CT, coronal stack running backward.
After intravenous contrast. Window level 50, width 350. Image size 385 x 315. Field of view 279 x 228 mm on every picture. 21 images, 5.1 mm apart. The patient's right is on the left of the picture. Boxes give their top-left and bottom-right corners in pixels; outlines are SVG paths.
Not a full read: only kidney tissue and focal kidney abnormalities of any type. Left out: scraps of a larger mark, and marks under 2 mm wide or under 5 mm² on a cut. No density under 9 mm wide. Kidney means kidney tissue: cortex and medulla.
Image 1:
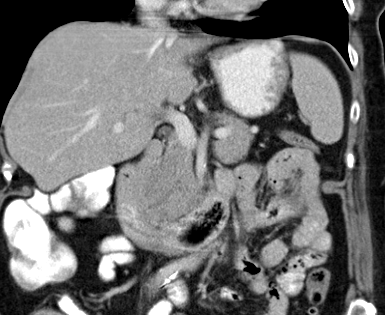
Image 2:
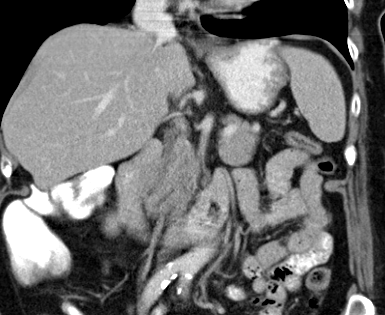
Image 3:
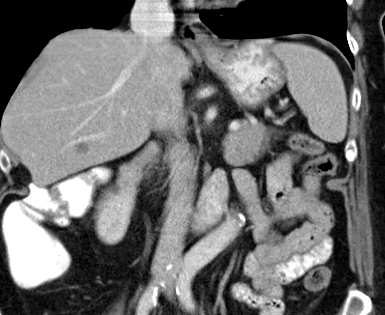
Right kidney: first seen on image 2. No focal abnormality is marked on images 1 to 3.
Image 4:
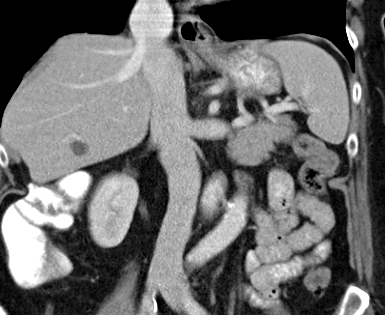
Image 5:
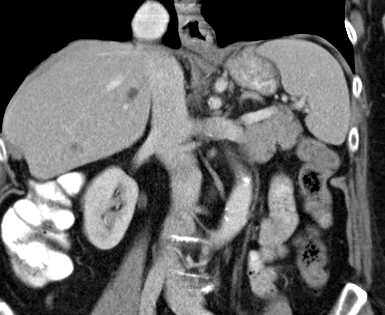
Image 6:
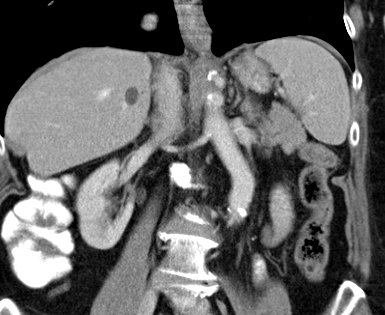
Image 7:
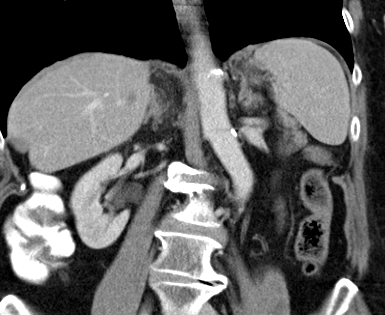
Image 4: right kidney x1=87 y1=171 x2=142 y2=250. No focal abnormality is marked on images 4 to 7.
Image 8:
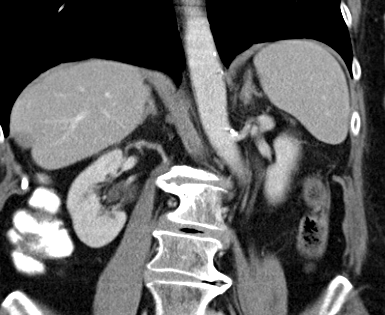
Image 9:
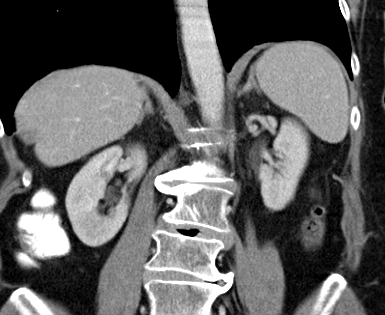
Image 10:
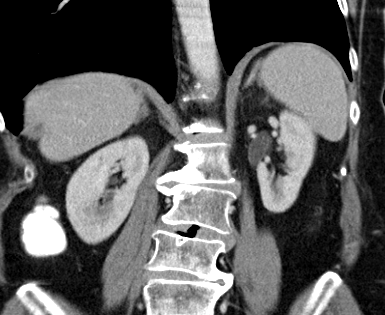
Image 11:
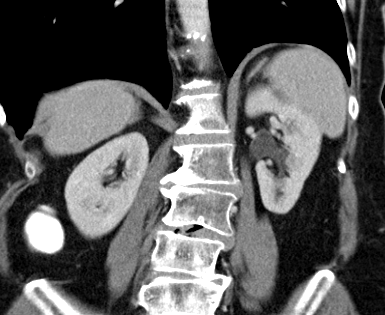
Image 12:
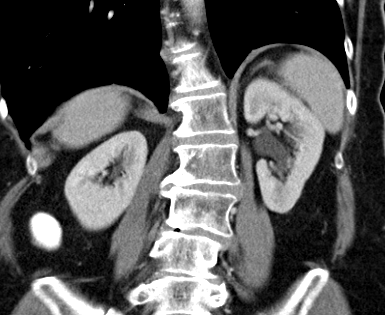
The left kidney comes into view on image 8. Image 9: left kidney x1=258 y1=117 x2=312 y2=213.
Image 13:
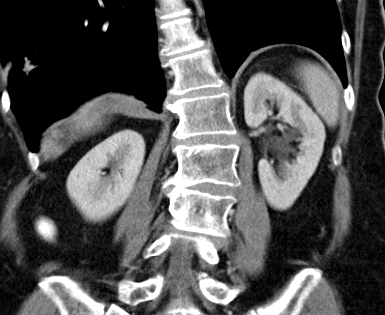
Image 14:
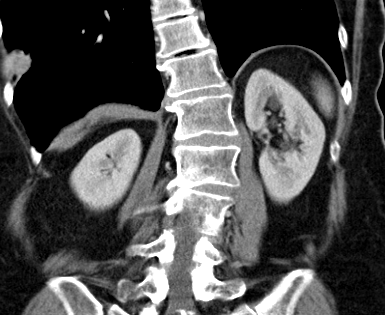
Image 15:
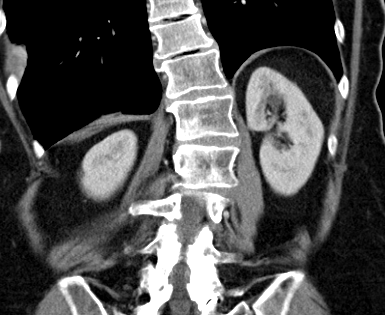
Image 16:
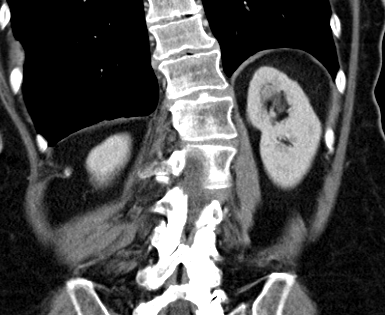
Image 14: right kidney x1=68 y1=126 x2=144 y2=211 and left kidney x1=242 y1=67 x2=328 y2=205.
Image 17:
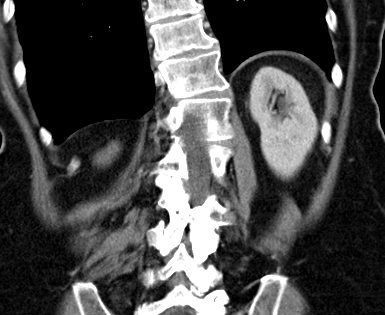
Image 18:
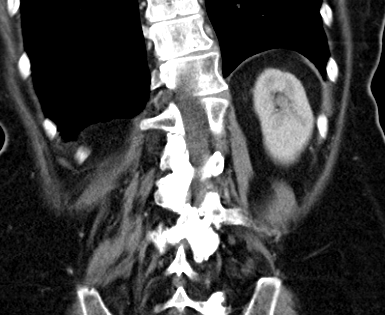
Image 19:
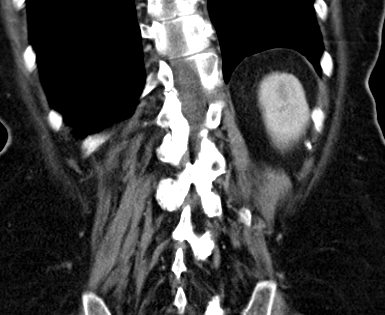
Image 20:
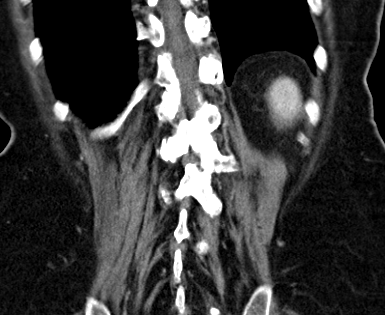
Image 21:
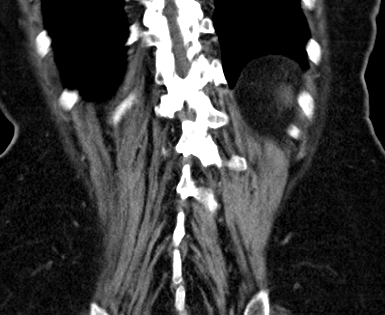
Images 17 to 21: no focal abnormality recorded. Right kidney: last seen on image 17. The left kidney ends on image 20.
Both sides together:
Right kidney: about 10.5 cm long, about 130 mL of kidney tissue.
Left kidney: about 11.5 cm long, about 140 mL of kidney tissue.